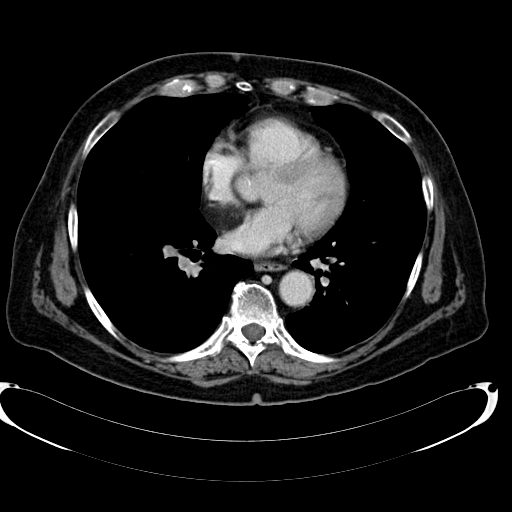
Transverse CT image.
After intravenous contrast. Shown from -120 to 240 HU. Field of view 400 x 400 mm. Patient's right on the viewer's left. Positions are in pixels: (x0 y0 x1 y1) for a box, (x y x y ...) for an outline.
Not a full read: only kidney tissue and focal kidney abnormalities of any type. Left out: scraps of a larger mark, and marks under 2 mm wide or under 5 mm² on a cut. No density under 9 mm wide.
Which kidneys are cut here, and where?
No kidney is on this slice, which lies about 11 cm above the level of the kidneys.
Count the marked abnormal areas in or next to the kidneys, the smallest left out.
None.